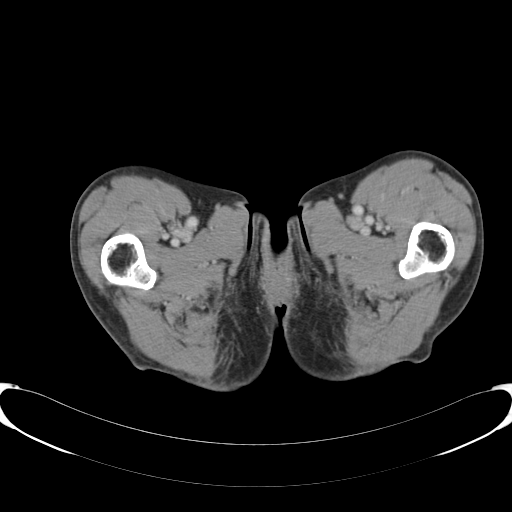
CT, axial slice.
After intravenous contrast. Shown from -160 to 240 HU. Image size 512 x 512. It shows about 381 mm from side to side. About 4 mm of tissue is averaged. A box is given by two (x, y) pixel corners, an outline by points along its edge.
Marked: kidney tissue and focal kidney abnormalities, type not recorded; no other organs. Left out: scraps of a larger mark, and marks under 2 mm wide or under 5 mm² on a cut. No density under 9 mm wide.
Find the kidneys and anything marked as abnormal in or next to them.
No kidney is on this slice, which lies roughly 20 cm below the level of the kidneys.